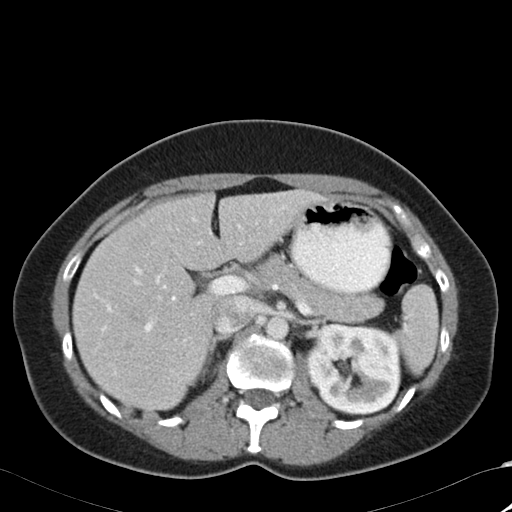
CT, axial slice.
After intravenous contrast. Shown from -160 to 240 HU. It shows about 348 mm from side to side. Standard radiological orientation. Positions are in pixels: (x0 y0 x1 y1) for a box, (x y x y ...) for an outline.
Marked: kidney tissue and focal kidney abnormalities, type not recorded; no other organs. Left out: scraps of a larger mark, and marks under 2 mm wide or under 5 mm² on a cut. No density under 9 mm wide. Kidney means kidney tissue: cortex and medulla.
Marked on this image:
The right kidney is not seen on this cut. Left kidney tissue: outline (329 325 344 325 345 327 363 327 369 329 384 330 388 332 394 339 398 355 399 389 394 399 388 405 373 412 344 413 330 407 323 400 320 395 320 390 311 383 309 377 309 353 316 346 320 331 324 327).
No focal abnormality is marked in the left kidney on this image.